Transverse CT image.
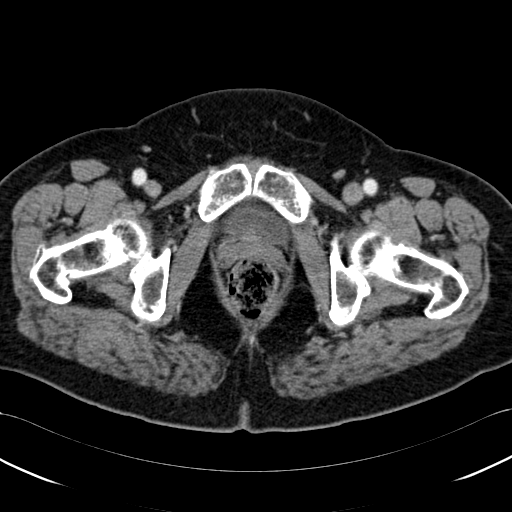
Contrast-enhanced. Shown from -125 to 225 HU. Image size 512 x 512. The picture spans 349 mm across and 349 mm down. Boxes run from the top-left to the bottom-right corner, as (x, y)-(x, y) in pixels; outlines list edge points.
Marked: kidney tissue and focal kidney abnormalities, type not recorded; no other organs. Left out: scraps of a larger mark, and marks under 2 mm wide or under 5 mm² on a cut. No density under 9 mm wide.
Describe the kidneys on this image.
The slice lies below the level of the kidneys, by about 18 cm; no kidney tissue is cut.